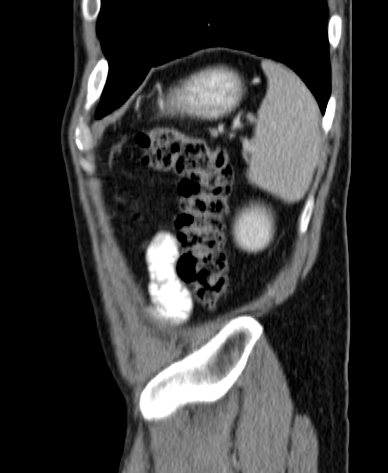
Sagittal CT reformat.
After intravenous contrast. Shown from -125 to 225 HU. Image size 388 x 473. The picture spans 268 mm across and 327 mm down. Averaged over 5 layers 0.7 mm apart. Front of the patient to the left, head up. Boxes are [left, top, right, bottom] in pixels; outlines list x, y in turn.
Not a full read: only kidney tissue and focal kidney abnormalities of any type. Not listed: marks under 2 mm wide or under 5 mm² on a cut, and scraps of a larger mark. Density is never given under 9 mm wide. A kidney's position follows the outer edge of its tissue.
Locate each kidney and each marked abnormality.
Left kidney tissue: [233, 204, 274, 252].
No focal abnormality is marked in the left kidney on this image.